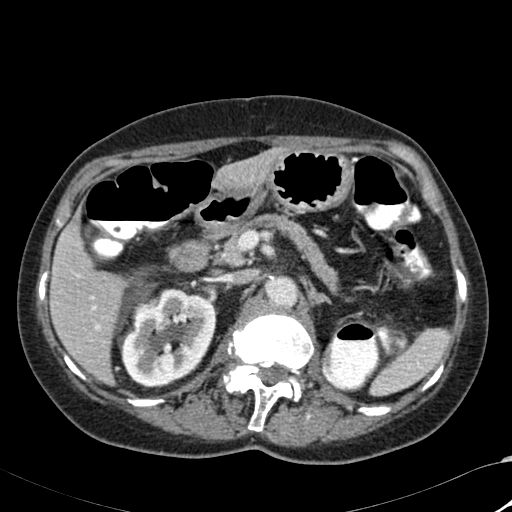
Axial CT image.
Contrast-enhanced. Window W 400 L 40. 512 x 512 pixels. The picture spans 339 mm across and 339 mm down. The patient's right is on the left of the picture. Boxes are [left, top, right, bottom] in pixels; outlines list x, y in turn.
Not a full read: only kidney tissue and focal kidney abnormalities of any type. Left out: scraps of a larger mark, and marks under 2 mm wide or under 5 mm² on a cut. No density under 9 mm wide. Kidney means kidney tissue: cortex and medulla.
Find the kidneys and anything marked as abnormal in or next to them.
Right kidney tissue: [120, 288, 217, 389]. There is no left kidney.
No focal abnormality is marked in the right kidney on this image.